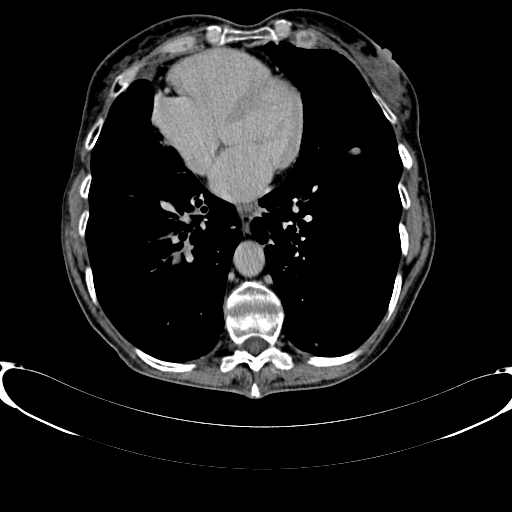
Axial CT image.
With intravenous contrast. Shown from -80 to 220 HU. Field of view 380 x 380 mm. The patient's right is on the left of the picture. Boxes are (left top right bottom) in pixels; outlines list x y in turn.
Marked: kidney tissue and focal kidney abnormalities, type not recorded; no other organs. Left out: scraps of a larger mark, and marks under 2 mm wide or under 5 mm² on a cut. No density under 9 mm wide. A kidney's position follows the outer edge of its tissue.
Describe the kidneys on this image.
This slice is about 5 cm above the level of the kidneys and shows no kidney.